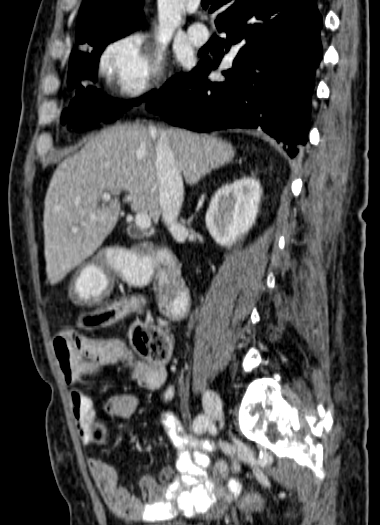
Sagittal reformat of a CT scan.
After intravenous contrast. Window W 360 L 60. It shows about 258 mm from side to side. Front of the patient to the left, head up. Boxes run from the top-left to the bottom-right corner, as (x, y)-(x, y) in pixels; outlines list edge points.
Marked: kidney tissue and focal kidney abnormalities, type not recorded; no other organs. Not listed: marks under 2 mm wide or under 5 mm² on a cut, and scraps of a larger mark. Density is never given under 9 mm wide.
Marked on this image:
Right kidney tissue: outline (249, 175) (252, 175) (258, 180) (262, 190) (261, 203) (259, 205) (255, 224) (249, 230) (249, 232) (233, 246) (228, 246) (226, 248) (223, 246) (219, 246) (214, 241) (206, 227) (206, 213) (208, 211) (209, 204) (218, 190) (240, 177) (247, 177).
No focal abnormality is recorded in the right kidney on this cut.